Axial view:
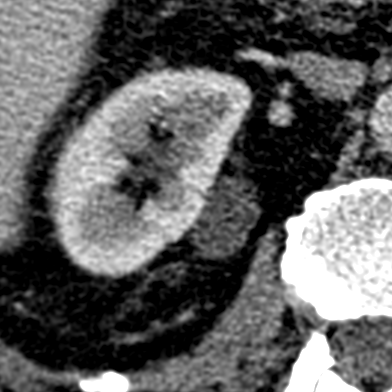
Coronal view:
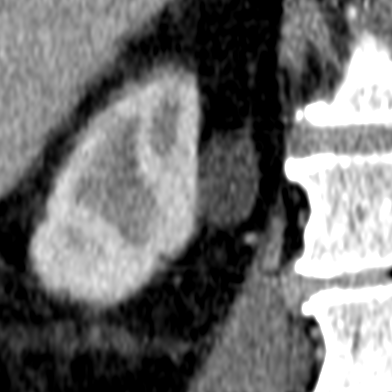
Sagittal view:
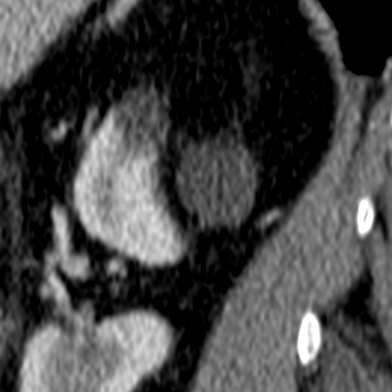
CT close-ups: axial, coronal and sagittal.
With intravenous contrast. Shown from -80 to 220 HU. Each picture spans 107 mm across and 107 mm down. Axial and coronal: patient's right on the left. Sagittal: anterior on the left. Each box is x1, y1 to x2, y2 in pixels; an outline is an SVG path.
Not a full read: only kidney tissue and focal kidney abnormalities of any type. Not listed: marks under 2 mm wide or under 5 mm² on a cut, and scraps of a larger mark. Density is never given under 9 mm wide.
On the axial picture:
Right kidney tissue: outline M190 68H206L209 71L221 72L214 75L233 80L244 86L247 91L251 90V109L246 117L242 139L210 189L197 217L174 243H171L159 255L150 258L144 264L132 270H123L119 276L92 273L86 270L85 263L70 251L58 222V209L55 204V172L58 167V154L64 144L76 132L88 111L116 86L152 71H187Z.
[{"finding": "abnormality", "kidney": "right", "site": "posteromedial part", "size": "23 by 16 mm", "density": "average density 15 HU, near water density, hypodense to the adjacent parenchyma (140 HU)", "location": "x1=193 y1=176 x2=259 y2=257"}]
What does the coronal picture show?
Right kidney tissue: x1=25 y1=64 x2=203 y2=308.
[{"finding": "abnormality", "kidney": "right", "site": "medial part", "size": "26 by 17 mm", "location": "x1=195 y1=132 x2=259 y2=229"}]
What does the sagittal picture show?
Right kidney tissue: in two parts, outline M133 311H143L164 317L171 342L164 357L152 367L133 391H21L24 356L44 334L63 332L69 337L88 342L98 330L105 316L123 315Z and outline M115 103L119 105L118 120L129 144L163 142V196L178 230L177 250L175 257L171 260L127 259L119 250L109 249L95 232L91 228L85 227L81 221L77 204L73 198L74 190L79 181L83 160L89 145L109 109Z (cut off by the picture's edge).
[{"finding": "abnormality", "kidney": "right", "site": "upper pole", "size": "16 by 15 mm", "location": "x1=115 y1=88 x2=170 y2=147"},
{"finding": "abnormality", "kidney": "right", "site": "posterior upper pole", "size": "30 by 23 mm", "location": "x1=177 y1=132 x2=260 y2=229"}]
Axial x1=193 y1=176 x2=259 y2=257, coronal x1=195 y1=132 x2=259 y2=229 and sagittal x1=177 y1=132 x2=260 y2=229 show the same abnormality: right kidney, posteromedial upper pole, 17 x 22 x 25 mm (transverse x AP x craniocaudal).